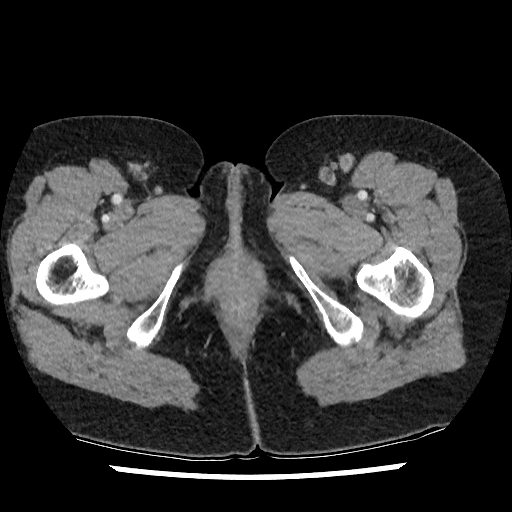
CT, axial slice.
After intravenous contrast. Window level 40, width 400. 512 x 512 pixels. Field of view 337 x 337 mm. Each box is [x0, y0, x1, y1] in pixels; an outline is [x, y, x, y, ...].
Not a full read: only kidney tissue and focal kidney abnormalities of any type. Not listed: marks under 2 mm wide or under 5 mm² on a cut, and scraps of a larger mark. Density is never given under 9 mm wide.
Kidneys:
This slice is roughly 24 cm below the level of the kidneys and shows no kidney.